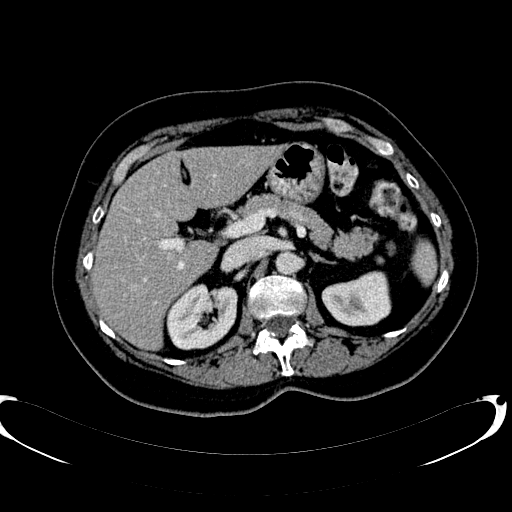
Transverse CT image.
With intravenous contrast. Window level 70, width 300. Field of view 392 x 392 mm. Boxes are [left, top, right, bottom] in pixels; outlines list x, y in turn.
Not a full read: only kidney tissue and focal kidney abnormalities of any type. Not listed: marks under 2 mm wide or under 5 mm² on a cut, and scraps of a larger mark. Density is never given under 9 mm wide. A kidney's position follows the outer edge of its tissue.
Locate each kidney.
Right kidney tissue: outline [200, 285, 204, 285, 208, 289, 208, 292, 210, 294, 212, 294, 214, 290, 220, 290, 222, 287, 230, 287, 231, 289, 234, 289, 238, 298, 234, 324, 231, 326, 226, 336, 224, 336, 221, 340, 212, 346, 202, 349, 179, 349, 172, 342, 170, 333, 168, 332, 168, 315, 170, 314, 171, 308, 174, 306, 174, 304, 188, 290, 190, 290, 192, 287]. Left kidney tissue: outline [376, 272, 383, 274, 388, 283, 389, 299, 391, 300, 391, 310, 389, 311, 388, 315, 380, 321, 378, 321, 376, 324, 364, 326, 349, 326, 344, 325, 343, 323, 338, 321, 325, 306, 322, 300, 323, 291, 327, 287, 336, 285, 337, 283, 354, 281, 360, 277, 365, 276, 366, 274], cut through its upper pole.
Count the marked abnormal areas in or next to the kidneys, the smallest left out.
None.
No focal abnormality is recorded in either kidney on this cut.